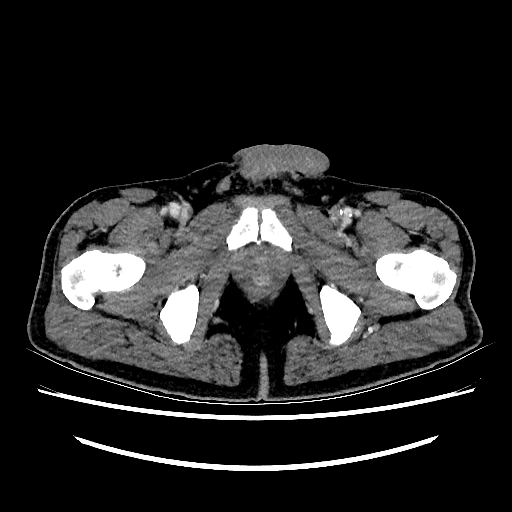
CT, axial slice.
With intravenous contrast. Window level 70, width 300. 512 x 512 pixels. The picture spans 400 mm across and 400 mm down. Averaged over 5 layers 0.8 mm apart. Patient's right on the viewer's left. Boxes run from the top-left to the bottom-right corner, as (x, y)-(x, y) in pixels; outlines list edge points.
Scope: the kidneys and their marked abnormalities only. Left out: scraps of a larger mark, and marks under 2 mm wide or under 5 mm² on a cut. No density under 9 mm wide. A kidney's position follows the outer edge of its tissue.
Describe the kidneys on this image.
This slice is about 20 cm below the level of the kidneys and shows no kidney.